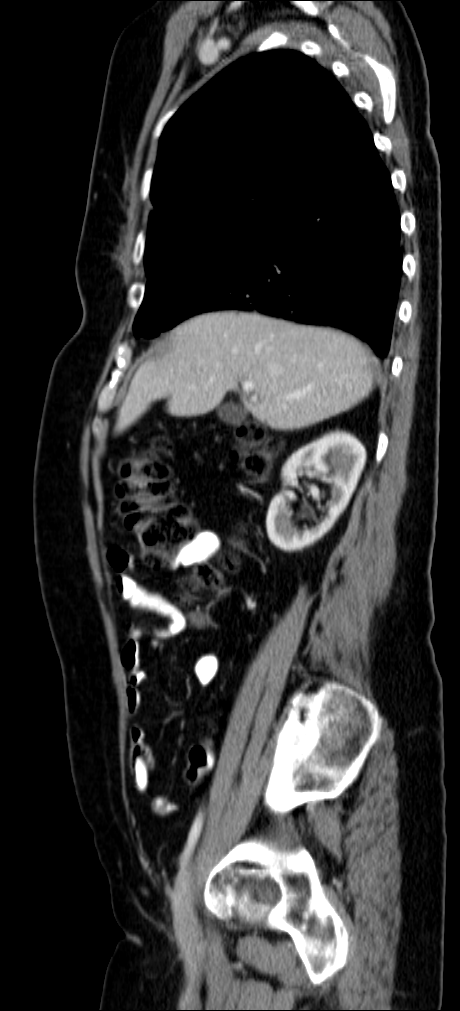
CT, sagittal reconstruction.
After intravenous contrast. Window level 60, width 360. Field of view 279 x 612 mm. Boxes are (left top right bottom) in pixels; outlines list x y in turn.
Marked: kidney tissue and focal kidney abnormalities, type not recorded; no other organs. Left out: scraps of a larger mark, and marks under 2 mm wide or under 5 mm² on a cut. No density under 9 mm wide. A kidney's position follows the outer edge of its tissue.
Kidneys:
Right kidney tissue: (264 429 368 553).
The right kidney shows no marked focal lesion here.